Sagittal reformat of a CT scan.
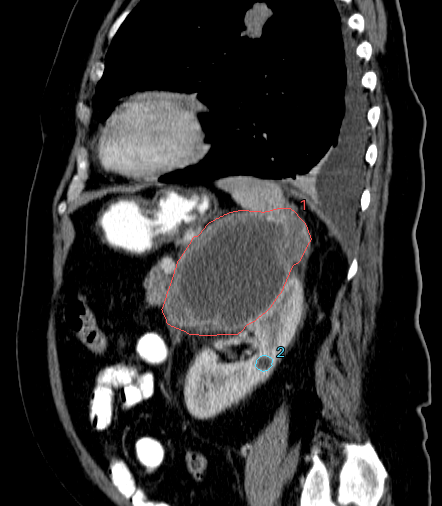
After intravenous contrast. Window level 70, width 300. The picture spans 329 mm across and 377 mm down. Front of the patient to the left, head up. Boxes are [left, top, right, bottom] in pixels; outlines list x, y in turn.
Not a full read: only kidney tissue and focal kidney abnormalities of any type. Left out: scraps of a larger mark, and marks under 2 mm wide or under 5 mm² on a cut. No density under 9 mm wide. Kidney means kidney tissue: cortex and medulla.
Left kidney tissue: outline [293, 278, 299, 278, 303, 283, 303, 310, 300, 316, 298, 326, 296, 328, 295, 335, 282, 358, 276, 364, 274, 370, 264, 382, 258, 385, 238, 403, 226, 409, 212, 419, 196, 419, 189, 413, 186, 407, 184, 390, 186, 376, 197, 355, 203, 349, 209, 347, 214, 351, 218, 359, 222, 363, 246, 363, 256, 351, 256, 340, 254, 332, 248, 328, 248, 323, 264, 312, 281, 291, 284, 282, 286, 280, 291, 280].
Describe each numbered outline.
1. 125 mm mass next to the left kidney, more likely adrenal than renal; mean about 30 HU, darker than the nearby kidney tissue (about 85 HU).
2. The left kidney has a lesion of 11 mm, posterior part, attenuation near 10 HU, near water density.